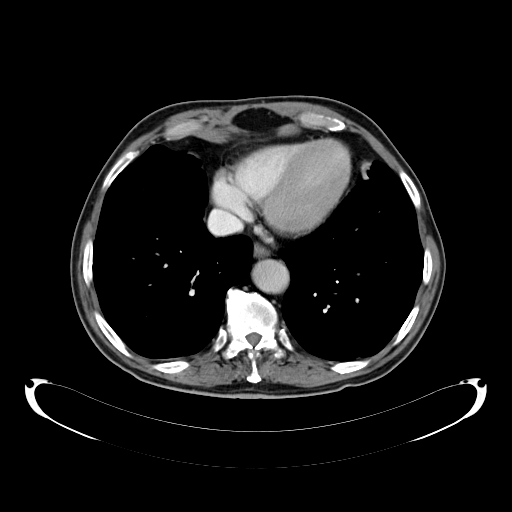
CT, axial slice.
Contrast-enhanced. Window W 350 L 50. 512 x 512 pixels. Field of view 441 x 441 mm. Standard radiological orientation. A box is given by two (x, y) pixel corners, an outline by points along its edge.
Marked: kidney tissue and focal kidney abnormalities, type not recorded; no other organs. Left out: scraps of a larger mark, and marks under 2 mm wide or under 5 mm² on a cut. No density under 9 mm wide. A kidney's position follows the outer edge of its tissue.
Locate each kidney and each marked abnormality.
The slice lies above the level of the kidneys, by about 6 cm; no kidney tissue is cut.